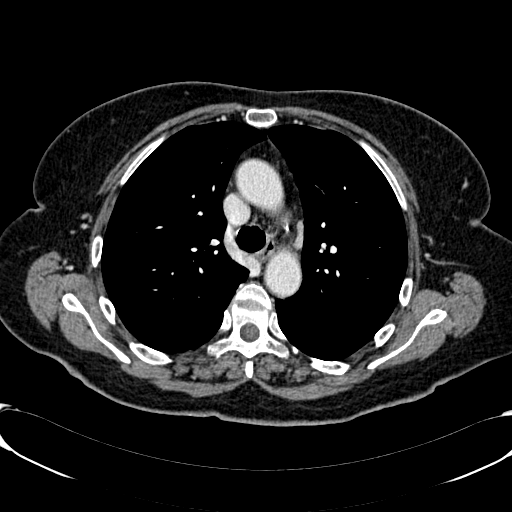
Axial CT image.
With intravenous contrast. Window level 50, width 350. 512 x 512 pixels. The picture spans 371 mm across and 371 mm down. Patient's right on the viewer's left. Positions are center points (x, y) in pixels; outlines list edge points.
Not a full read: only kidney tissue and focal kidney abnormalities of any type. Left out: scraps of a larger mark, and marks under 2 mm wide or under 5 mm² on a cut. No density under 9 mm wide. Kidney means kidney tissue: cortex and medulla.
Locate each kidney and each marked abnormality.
This slice is about 15 cm above the level of the kidneys and shows no kidney.